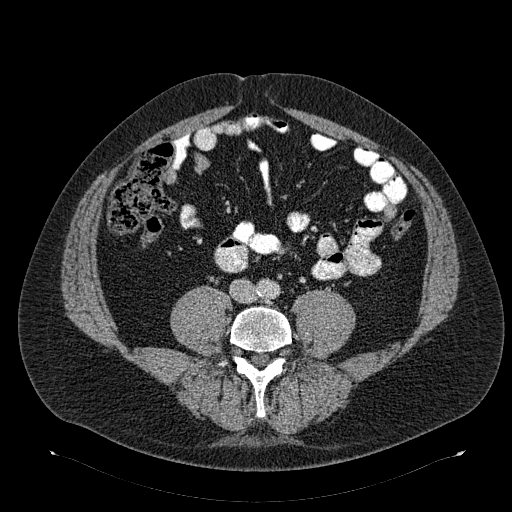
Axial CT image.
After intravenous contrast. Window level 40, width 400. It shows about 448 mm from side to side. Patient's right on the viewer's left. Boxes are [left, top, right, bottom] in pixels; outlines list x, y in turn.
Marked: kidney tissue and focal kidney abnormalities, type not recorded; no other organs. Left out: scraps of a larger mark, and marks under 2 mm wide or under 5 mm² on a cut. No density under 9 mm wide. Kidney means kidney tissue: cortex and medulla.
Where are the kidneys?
The slice lies below the level of the kidneys, by about 3 cm; no kidney tissue is cut.
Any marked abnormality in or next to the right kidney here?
No.
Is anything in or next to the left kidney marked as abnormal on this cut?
No.